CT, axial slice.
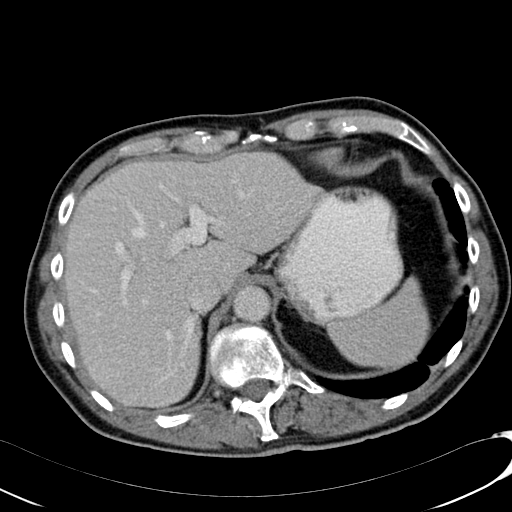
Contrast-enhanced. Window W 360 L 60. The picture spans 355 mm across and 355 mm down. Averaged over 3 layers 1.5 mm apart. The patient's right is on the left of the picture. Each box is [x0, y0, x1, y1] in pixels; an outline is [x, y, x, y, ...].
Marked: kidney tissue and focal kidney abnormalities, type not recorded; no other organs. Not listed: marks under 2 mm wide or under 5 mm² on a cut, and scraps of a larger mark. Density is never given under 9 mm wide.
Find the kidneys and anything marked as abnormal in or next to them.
This slice is less than 3 cm above the level of the kidneys and shows no kidney.